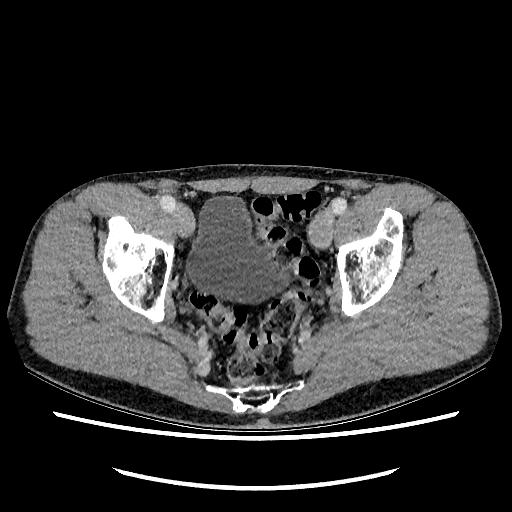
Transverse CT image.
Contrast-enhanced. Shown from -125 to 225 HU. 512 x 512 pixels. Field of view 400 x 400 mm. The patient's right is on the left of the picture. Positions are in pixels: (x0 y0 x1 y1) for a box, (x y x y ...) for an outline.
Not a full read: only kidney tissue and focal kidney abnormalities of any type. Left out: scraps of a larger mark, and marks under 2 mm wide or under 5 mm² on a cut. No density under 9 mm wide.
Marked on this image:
The slice lies below the level of the kidneys, by about 16 cm; no kidney tissue is cut.